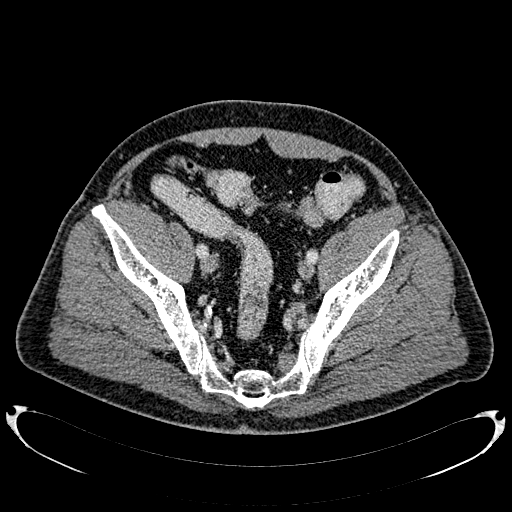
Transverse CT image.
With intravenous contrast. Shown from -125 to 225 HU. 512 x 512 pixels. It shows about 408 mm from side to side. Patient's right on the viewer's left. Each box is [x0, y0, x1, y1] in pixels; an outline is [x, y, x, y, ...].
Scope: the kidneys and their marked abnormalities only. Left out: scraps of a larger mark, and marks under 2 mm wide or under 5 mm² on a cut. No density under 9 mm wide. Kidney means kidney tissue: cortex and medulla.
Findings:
No kidney is on this slice, which lies roughly 9 cm below the level of the kidneys.